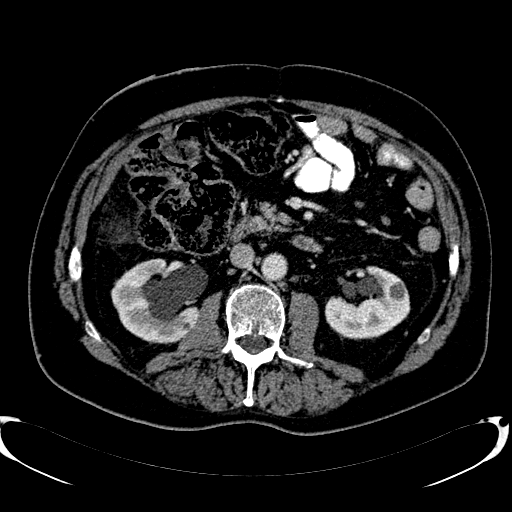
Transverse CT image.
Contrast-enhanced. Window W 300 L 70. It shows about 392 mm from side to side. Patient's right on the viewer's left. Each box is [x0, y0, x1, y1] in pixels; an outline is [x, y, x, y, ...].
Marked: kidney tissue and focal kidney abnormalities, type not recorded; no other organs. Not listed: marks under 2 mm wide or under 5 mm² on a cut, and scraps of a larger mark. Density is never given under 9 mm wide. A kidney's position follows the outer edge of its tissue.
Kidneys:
Right kidney [110, 257, 202, 344]; the slice crosses its interpolar region. Left kidney tissue: [323, 264, 412, 340], at the level of its interpolar region.
6 x 6 mm abnormality of the right kidney, posteromedial part, at [183, 322, 192, 331]. 14 x 14 mm abnormality of the left kidney, anterolateral part, at [387, 281, 406, 301]; mean about 40 HU, hypodense to the adjacent parenchyma (130 HU).
Impression: two marked abnormalities on this image; the largest, on the left, measures 14 x 14 mm.